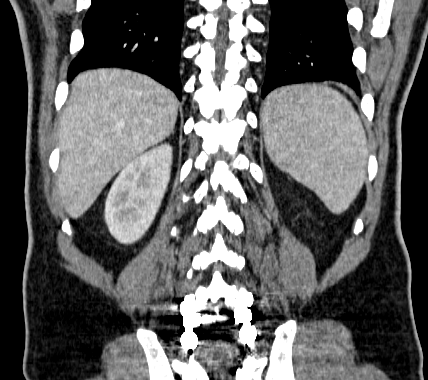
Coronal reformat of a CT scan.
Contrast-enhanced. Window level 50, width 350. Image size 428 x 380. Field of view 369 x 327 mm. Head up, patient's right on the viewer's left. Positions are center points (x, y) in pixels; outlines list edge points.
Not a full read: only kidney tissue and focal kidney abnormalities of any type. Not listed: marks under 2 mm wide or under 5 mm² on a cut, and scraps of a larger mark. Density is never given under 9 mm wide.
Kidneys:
Right kidney tissue: outline (164, 145) (168, 145) (172, 148) (172, 160) (170, 174) (167, 180) (163, 200) (158, 207) (156, 216) (154, 217) (151, 225) (144, 235) (133, 244) (123, 244) (110, 233) (104, 216) (104, 210) (106, 208) (106, 202) (109, 192) (117, 176) (132, 160) (150, 150) (154, 150) (159, 146). No left kidney on this image.
No focal abnormality is marked in the right kidney on this image.